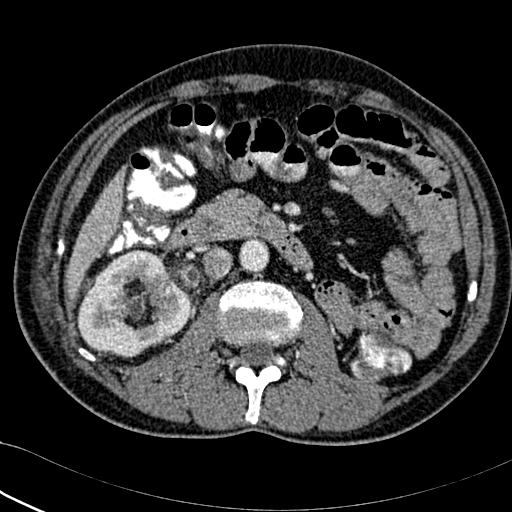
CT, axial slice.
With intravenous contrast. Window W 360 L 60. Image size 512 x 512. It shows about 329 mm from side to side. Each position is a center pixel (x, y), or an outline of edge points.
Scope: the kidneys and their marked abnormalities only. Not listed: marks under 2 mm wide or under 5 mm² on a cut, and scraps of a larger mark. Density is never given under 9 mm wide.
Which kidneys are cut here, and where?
Right kidney tissue: outline (134, 250) (148, 251) (154, 256) (156, 256) (154, 258) (158, 260) (159, 256) (165, 272) (164, 276) (169, 279) (174, 285) (176, 284) (176, 288) (179, 291) (188, 296) (188, 300) (191, 304) (191, 312) (186, 324) (179, 327) (169, 336) (164, 337) (154, 346) (150, 347) (144, 352) (139, 353) (138, 355) (120, 356) (115, 354) (114, 352) (105, 352) (108, 351) (108, 349) (93, 348) (85, 342) (79, 326) (79, 312) (86, 295) (95, 287) (95, 282) (98, 277) (123, 254). The left kidney is absent.
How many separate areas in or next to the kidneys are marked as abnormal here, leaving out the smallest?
One.
The right kidney has an abnormality of 2.9 x 1.8 cm, medial part, outline (157, 276) (166, 281) (166, 283) (162, 283) (161, 284) (162, 284) (169, 285) (169, 288) (166, 290) (164, 294) (166, 295) (170, 292) (173, 292) (177, 298) (179, 311) (171, 319) (166, 319) (162, 316) (156, 317) (153, 315) (153, 311) (159, 307) (157, 306) (151, 306) (149, 301) (150, 293) (146, 290) (146, 285) (148, 283) (153, 282); about 75 HU inside, darker than the nearby kidney tissue (about 155 HU).